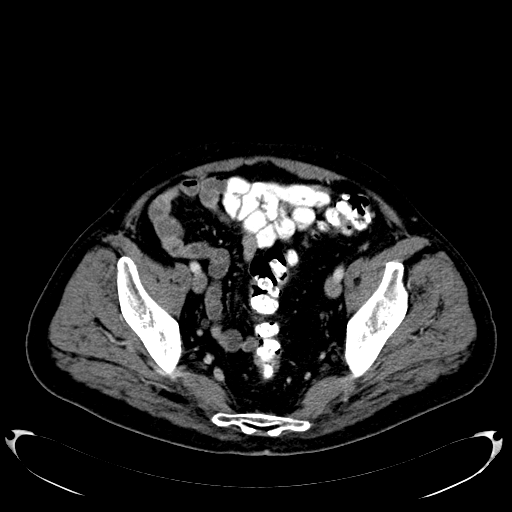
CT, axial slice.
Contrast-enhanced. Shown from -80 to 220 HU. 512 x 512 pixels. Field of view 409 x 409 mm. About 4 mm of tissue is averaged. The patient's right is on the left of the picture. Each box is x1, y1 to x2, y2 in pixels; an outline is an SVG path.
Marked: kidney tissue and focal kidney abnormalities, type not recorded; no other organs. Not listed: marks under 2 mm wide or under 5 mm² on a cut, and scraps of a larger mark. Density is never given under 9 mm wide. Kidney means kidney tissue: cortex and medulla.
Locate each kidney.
No kidney is on this slice, which lies roughly 13 cm below the level of the kidneys.
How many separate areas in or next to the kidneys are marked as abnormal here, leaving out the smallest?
None.